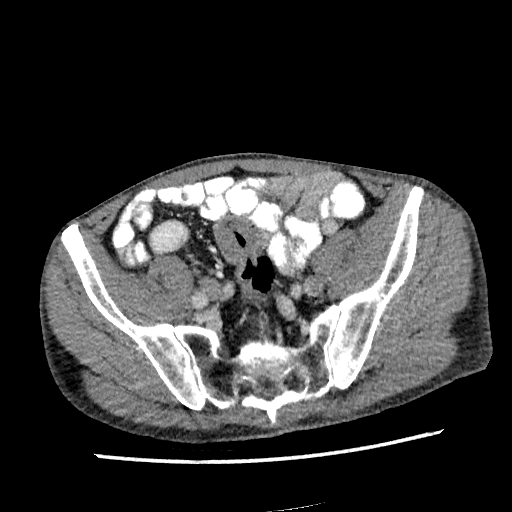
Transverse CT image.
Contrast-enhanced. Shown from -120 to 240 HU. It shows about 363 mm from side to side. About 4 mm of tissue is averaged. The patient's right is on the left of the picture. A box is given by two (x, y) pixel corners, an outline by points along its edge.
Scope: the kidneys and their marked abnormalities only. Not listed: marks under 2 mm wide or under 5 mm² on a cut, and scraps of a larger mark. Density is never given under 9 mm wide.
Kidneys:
No kidney is on this slice, which lies roughly 7 cm below the level of the kidneys.